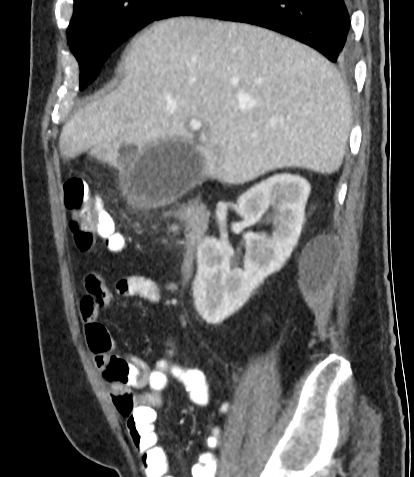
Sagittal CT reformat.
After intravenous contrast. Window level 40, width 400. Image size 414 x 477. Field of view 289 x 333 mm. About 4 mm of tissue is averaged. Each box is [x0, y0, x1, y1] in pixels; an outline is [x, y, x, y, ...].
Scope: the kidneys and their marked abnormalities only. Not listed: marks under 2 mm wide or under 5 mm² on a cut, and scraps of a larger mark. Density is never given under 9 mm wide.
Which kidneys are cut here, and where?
Right kidney [193, 170, 312, 327].
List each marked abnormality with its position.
No focal abnormality is marked in the right kidney on this image.